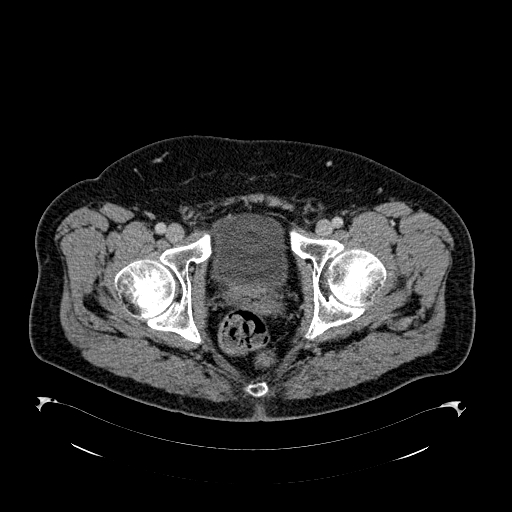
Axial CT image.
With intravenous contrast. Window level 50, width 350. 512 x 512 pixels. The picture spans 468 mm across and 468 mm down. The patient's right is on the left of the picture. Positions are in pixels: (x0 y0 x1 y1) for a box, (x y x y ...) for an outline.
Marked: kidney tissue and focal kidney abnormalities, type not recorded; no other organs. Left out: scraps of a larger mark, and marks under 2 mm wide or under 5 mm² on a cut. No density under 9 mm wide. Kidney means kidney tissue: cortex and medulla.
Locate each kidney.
This slice is roughly 21 cm below the level of the kidneys and shows no kidney.
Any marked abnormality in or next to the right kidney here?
No.
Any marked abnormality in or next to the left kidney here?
No.